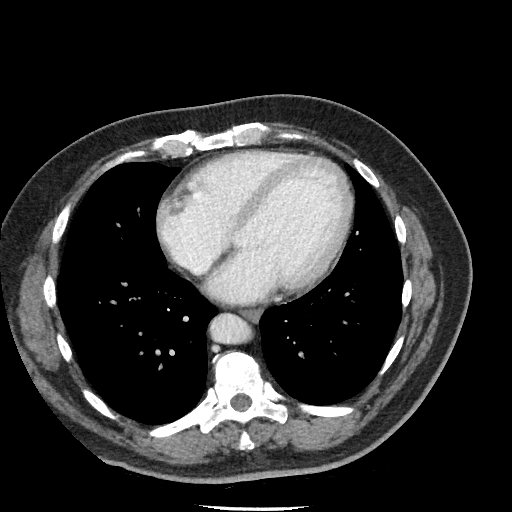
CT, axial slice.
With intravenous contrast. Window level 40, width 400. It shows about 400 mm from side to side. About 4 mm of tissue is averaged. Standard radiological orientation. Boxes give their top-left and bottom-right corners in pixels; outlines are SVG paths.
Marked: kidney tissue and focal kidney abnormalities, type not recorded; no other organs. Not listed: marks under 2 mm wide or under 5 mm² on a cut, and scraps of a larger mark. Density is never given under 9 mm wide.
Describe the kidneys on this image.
This slice is roughly 6 cm above the level of the kidney and shows no kidney.